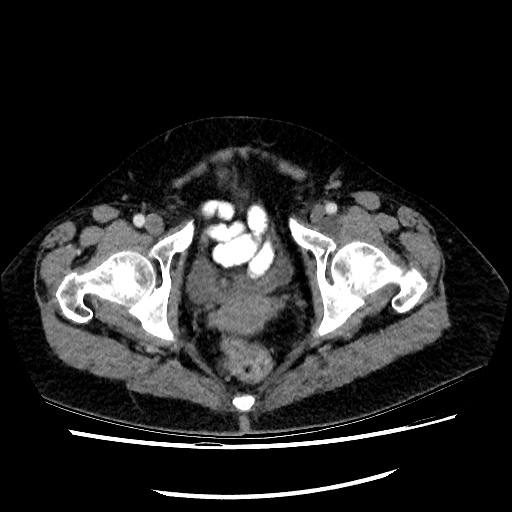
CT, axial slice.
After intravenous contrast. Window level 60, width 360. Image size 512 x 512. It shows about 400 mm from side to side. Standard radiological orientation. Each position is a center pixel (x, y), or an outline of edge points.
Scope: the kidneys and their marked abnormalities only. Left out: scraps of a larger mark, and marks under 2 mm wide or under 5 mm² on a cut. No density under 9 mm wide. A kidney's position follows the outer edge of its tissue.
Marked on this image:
This slice is about 14 cm below the level of the kidneys and shows no kidney.